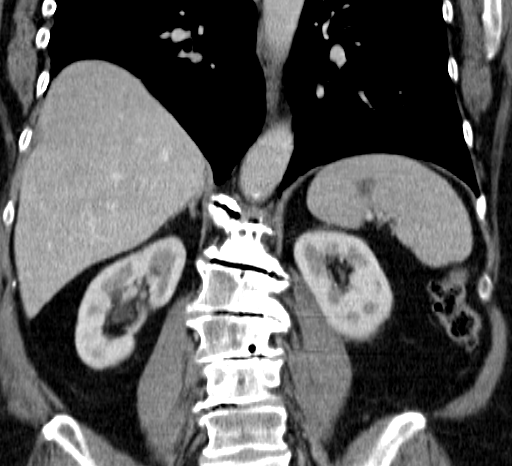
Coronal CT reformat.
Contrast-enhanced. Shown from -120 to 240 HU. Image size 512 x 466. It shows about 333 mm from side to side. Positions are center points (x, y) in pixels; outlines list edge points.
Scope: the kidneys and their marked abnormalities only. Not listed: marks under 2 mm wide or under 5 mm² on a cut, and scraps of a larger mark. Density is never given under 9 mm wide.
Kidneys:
Right kidney tissue: outline (167, 237) (179, 238) (186, 250) (186, 262) (177, 284) (177, 287) (171, 299) (165, 306) (153, 308) (150, 302) (151, 285) (147, 280) (138, 281) (135, 284) (136, 291) (132, 295) (124, 295) (121, 292) (116, 293) (111, 300) (111, 306) (105, 318) (103, 330) (109, 338) (115, 338) (125, 334) (132, 326) (137, 326) (137, 329) (134, 331) (134, 344) (131, 353) (125, 360) (123, 360) (113, 367) (98, 370) (88, 366) (78, 353) (75, 338) (78, 313) (81, 302) (85, 296) (89, 285) (97, 275) (109, 265) (111, 265) (121, 258) (140, 251) (153, 242). Left kidney tissue: outline (319, 229) (333, 231) (337, 233) (343, 233) (347, 235) (355, 235) (361, 238) (374, 253) (391, 287) (393, 295) (393, 305) (390, 315) (379, 327) (378, 330) (367, 339) (356, 340) (344, 337) (330, 324) (298, 269) (295, 259) (295, 243) (303, 233).
The right kidney shows no marked focal lesion here.